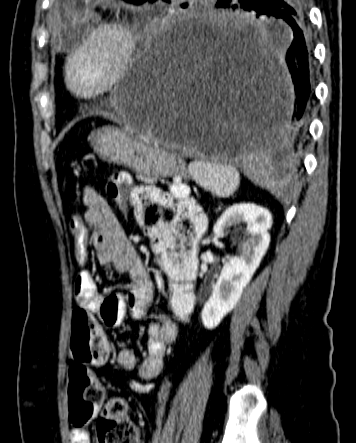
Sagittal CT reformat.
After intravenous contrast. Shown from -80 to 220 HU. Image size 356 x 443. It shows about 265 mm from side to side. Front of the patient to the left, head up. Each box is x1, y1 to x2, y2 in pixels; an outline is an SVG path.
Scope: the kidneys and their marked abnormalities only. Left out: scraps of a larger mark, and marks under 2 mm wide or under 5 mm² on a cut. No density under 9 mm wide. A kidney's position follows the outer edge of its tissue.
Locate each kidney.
Left kidney tissue: x1=199 y1=200 x2=275 y2=331.
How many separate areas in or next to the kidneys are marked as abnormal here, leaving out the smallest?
None.
No focal abnormality is marked in the left kidney on this image.